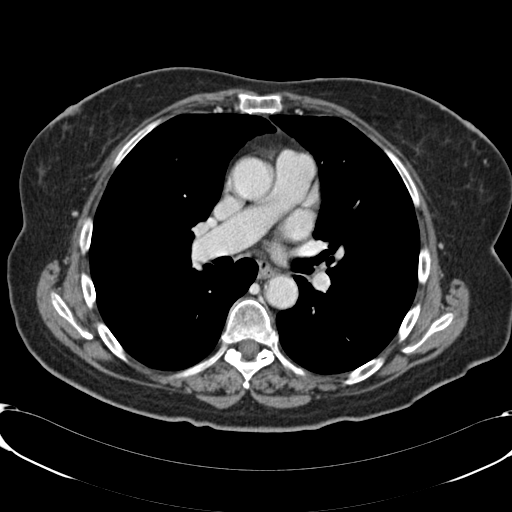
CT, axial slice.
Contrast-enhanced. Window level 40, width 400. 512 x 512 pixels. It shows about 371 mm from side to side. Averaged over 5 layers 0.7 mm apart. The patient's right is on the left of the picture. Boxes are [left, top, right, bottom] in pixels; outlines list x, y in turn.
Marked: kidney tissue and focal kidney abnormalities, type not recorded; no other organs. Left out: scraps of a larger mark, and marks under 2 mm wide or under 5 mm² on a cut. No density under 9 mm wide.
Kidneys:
No kidney is on this slice, which lies about 12 cm above the level of the kidneys.